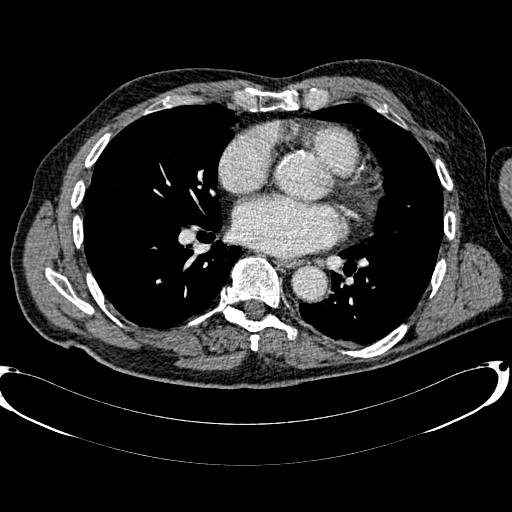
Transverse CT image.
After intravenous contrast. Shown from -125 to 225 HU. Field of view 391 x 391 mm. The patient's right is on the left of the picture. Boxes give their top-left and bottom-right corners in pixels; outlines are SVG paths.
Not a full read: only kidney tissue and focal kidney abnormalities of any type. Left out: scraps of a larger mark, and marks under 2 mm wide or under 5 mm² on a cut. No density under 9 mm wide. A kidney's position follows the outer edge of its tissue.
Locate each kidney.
No kidney is on this slice, which lies roughly 12 cm above the level of the kidneys.
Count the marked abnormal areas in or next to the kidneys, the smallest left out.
None.